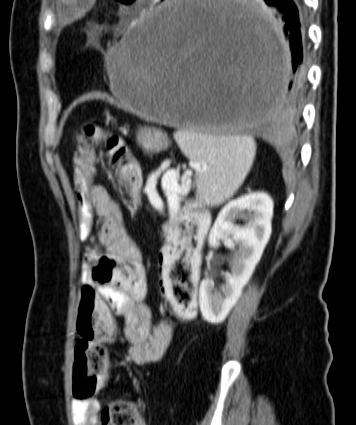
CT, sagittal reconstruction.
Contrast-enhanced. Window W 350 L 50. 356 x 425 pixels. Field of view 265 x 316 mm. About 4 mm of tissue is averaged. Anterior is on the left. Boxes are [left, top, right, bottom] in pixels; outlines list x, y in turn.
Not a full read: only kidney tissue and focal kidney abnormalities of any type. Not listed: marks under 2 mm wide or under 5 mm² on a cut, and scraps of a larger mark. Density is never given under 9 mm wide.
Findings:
Left kidney tissue: outline [250, 192, 267, 193, 272, 198, 274, 204, 272, 215, 272, 232, 268, 239, 264, 252, 256, 265, 249, 281, 241, 292, 236, 304, 229, 311, 222, 322, 210, 323, 204, 320, 199, 309, 199, 288, 201, 282, 203, 280, 210, 280, 212, 290, 217, 293, 221, 292, 225, 284, 224, 281, 230, 273, 229, 264, 233, 259, 236, 251, 232, 236, 225, 236, 221, 238, 218, 241, 218, 247, 212, 248, 210, 247, 208, 242, 210, 233, 219, 215, 220, 210, 232, 200, 238, 199, 242, 195].
The left kidney shows no marked focal abnormality here.